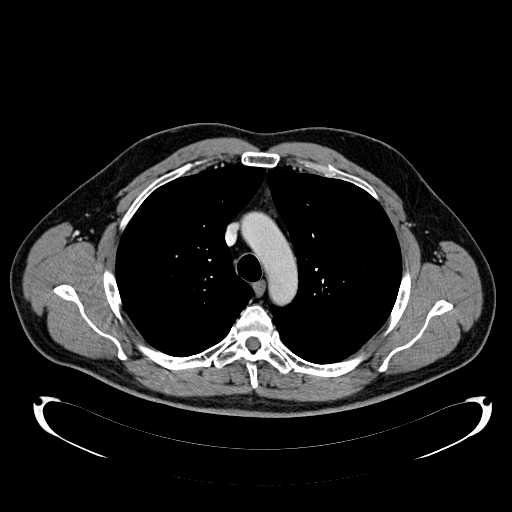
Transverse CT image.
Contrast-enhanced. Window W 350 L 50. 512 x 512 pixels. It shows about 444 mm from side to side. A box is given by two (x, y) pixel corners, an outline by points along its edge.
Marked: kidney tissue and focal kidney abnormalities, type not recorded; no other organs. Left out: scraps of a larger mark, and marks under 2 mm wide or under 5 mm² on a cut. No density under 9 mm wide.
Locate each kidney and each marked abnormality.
The slice lies above the level of the kidneys, by about 21 cm; no kidney tissue is cut.